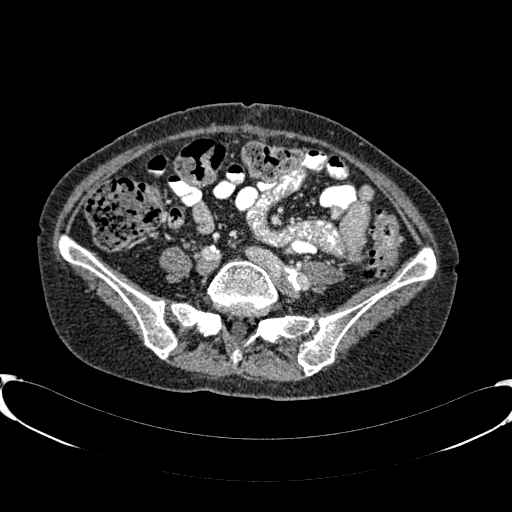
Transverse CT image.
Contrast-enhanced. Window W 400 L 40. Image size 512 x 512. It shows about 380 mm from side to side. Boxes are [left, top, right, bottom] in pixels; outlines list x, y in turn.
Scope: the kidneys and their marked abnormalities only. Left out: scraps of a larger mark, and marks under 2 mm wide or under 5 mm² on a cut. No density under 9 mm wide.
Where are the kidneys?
This slice is less than 3 cm below the level of the kidney and shows no kidney.
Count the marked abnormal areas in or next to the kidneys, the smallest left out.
None.